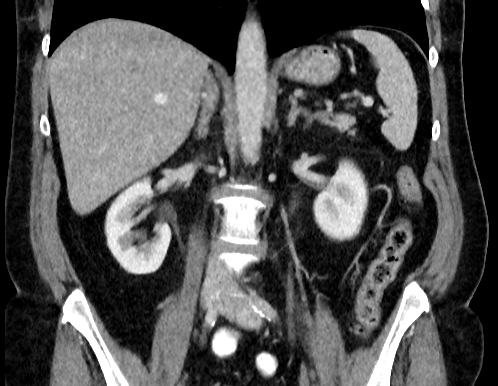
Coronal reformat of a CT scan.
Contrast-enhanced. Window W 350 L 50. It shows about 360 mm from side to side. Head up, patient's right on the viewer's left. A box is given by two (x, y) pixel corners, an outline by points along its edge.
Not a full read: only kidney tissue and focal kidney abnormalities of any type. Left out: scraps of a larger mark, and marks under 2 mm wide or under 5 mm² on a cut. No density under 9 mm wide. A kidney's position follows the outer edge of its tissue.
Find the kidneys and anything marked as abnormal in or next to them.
The right renal parenchyma is at (104, 177)-(173, 277). Left kidney tissue: (312, 161)-(369, 241).
No focal abnormality is recorded in either kidney on this cut.